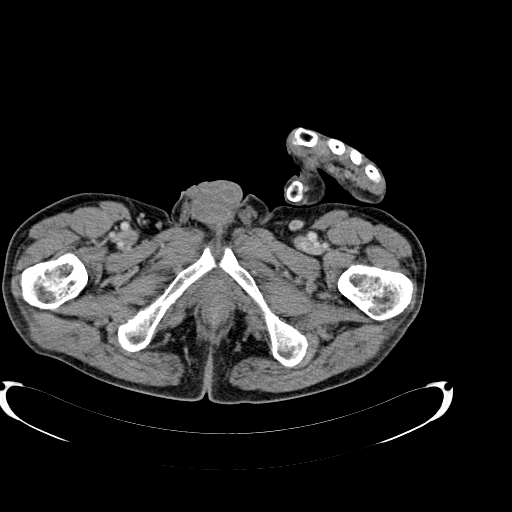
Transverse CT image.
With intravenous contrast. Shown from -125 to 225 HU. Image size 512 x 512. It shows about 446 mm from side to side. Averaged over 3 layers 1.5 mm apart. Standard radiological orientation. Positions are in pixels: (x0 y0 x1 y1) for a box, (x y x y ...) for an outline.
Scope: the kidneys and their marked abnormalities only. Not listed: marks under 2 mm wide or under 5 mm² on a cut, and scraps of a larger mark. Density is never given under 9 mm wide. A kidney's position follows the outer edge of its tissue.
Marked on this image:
No kidney is on this slice, which lies about 21 cm below the level of the kidneys.